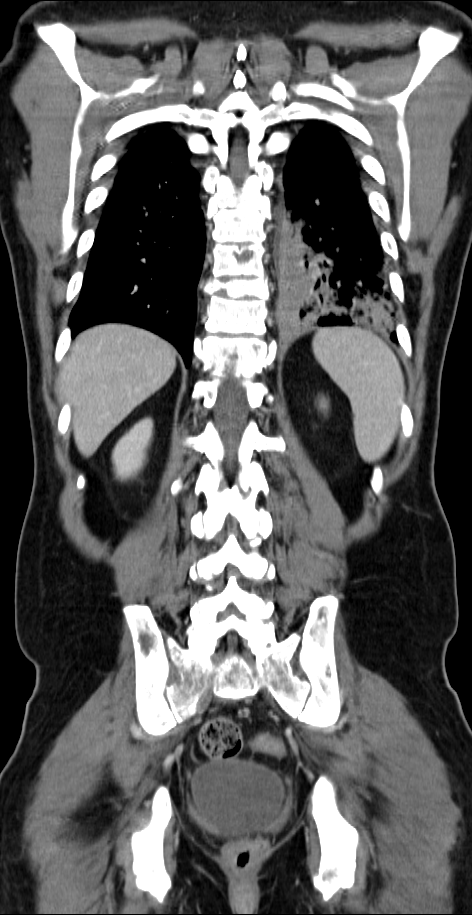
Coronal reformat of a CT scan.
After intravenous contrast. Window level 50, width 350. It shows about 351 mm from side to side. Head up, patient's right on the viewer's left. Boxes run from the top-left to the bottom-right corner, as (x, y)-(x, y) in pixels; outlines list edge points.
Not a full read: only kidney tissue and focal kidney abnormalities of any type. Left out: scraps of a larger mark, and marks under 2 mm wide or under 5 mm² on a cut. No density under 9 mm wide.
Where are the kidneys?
Right kidney tissue: (111, 417)-(154, 480). Left kidney tissue: (319, 399)-(330, 411).
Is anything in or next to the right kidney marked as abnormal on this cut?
No. No focal abnormality is marked in the right kidney on this image.
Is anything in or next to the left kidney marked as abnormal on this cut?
No. The left kidney shows no marked abnormality here.